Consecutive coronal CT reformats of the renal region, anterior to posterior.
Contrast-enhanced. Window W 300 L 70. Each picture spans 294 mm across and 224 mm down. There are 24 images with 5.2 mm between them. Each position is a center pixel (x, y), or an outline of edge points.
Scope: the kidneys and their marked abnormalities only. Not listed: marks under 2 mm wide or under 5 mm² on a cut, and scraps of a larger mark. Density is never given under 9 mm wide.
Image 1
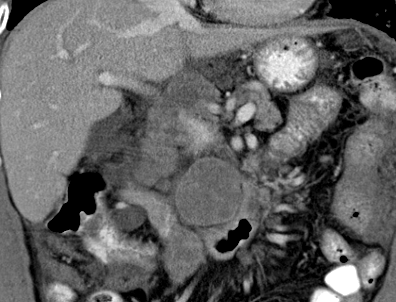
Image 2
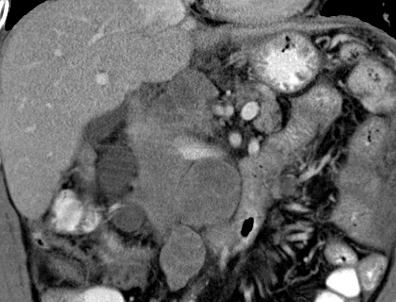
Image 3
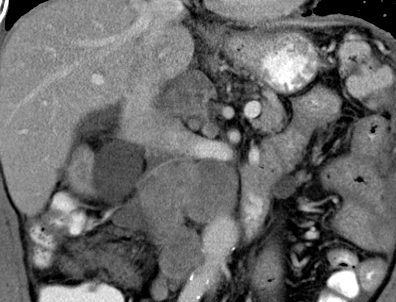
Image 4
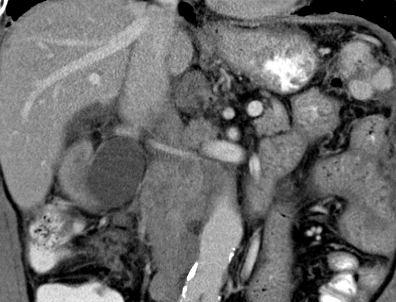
The right kidney comes into view on image 2. On image 2, right kidney center (86, 164). Images 1 to 4: no focal lesion recorded.
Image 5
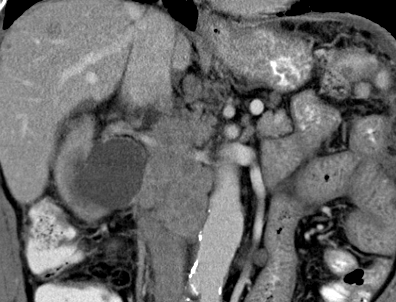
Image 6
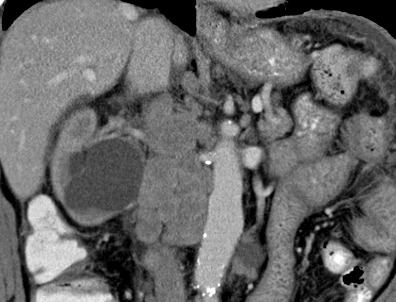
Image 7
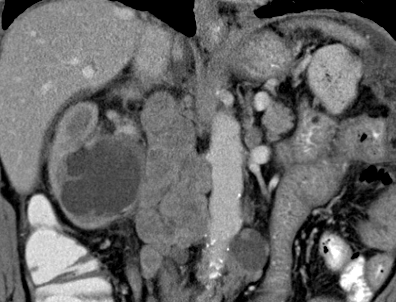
On image 5, right kidney center (80, 170).
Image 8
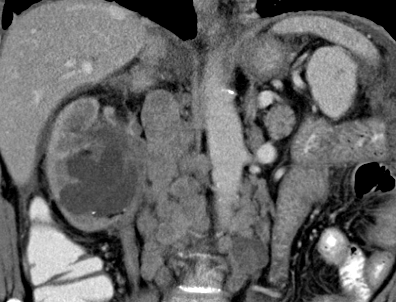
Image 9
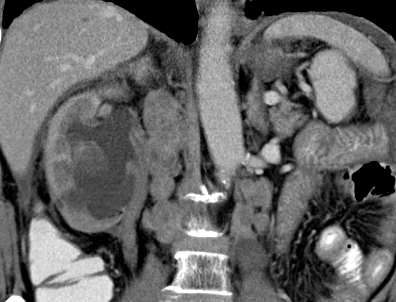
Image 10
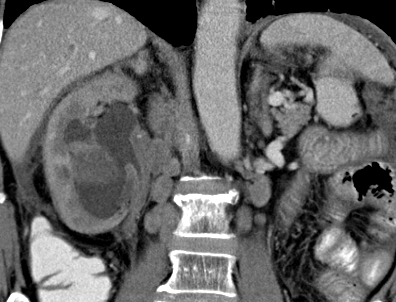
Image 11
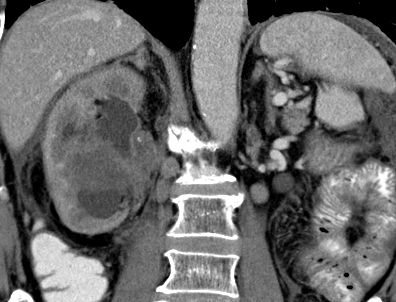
On image 11, right kidney outline (117, 64) (132, 71) (140, 79) (146, 96) (145, 100) (139, 104) (140, 108) (132, 108) (132, 105) (129, 102) (121, 100) (116, 96) (99, 98) (94, 102) (93, 107) (88, 115) (88, 121) (90, 124) (86, 131) (73, 137) (62, 137) (55, 139) (53, 141) (53, 151) (51, 156) (54, 159) (65, 163) (65, 173) (75, 182) (73, 185) (75, 188) (87, 191) (78, 195) (75, 198) (78, 205) (84, 210) (87, 216) (104, 218) (115, 212) (123, 205) (126, 205) (129, 209) (125, 220) (112, 231) (100, 232) (97, 234) (79, 234) (72, 231) (64, 223) (54, 202) (55, 202) (51, 198) (49, 191) (49, 182) (46, 176) (46, 168) (43, 162) (40, 137) (44, 121) (57, 99) (77, 81) (100, 69). The right kidney has a focal lesion of 6 x 3 mm, seen on image 9, center (60, 205). Another focal lesion on the right continues beyond image 11. The left kidney shows a focal lesion that goes on past image 11.
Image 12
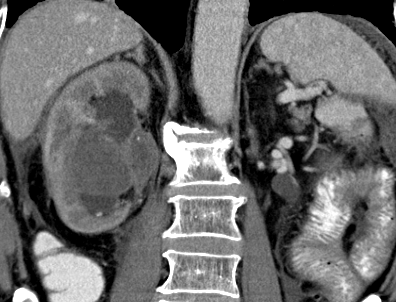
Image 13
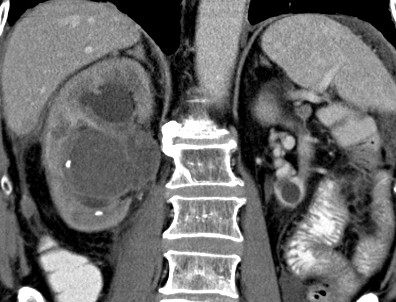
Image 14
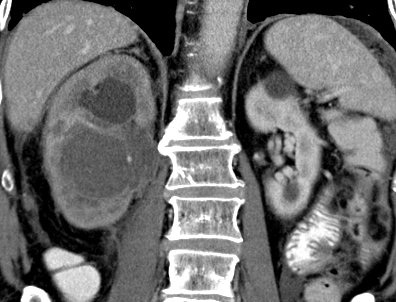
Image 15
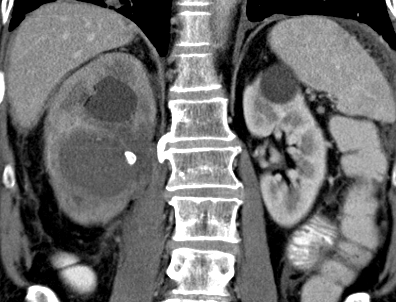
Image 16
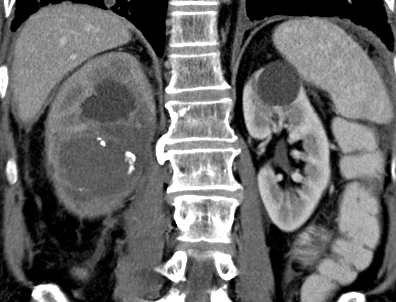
Left kidney: first seen on image 13. On image 12, right kidney outline (114, 60) (119, 60) (133, 65) (146, 79) (152, 97) (147, 104) (147, 109) (142, 111) (135, 109) (129, 100) (129, 97) (123, 93) (111, 91) (105, 94) (95, 95) (90, 99) (88, 103) (88, 113) (90, 116) (96, 118) (99, 125) (80, 126) (67, 135) (58, 138) (53, 142) (50, 153) (50, 156) (52, 159) (61, 164) (62, 172) (69, 183) (67, 185) (69, 188) (97, 194) (83, 196) (80, 198) (81, 203) (92, 216) (105, 215) (119, 201) (126, 200) (130, 203) (129, 215) (127, 216) (125, 221) (117, 228) (114, 228) (109, 231) (98, 232) (95, 234) (85, 234) (74, 231) (64, 222) (60, 216) (55, 201) (51, 197) (47, 173) (43, 162) (43, 153) (40, 136) (44, 118) (48, 112) (51, 102) (65, 87) (74, 79) (95, 67). 25 x 17 mm focal lesion of the left kidney, anterior lower third, seen from image 11 to 14; on image 12 it is at center (285, 188); attenuation near 10 HU, close to water in density. The right kidney shows a focal lesion that goes on past image 16. Another focal lesion on the left continues beyond image 16.
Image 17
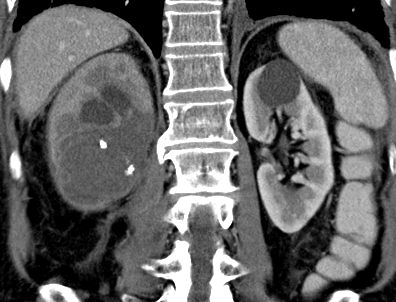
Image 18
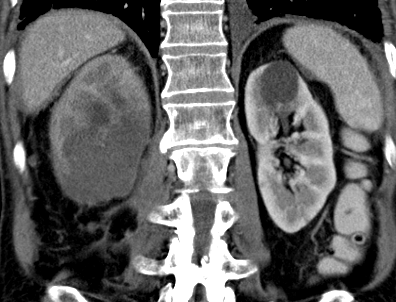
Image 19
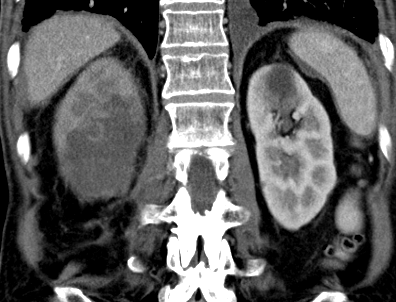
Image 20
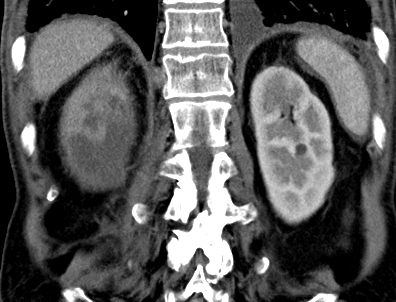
Image 20: right kidney outline (97, 70) (104, 73) (116, 74) (128, 81) (136, 96) (136, 100) (132, 104) (133, 109) (136, 115) (124, 114) (87, 117) (77, 127) (72, 146) (66, 151) (60, 142) (62, 138) (61, 133) (63, 128) (63, 120) (59, 117) (59, 114) (65, 109) (67, 103) (76, 94) (82, 83) (86, 79) (91, 78) and left kidney center (292, 144). Focal lesion of the left kidney, lateral lower third, on image 18 at center (307, 220). The left kidney has a focal lesion of 6 x 5 mm, medial part, at the junction of the lower third and middle third, on image 19 at center (262, 184). Focal lesion of the left kidney, anterior upper third, 37 x 33 mm, seen from image 13 to 19; on image 17 it is at outline (278, 58) (285, 59) (294, 65) (301, 79) (302, 88) (296, 100) (287, 104) (270, 107) (260, 102) (254, 93) (258, 88) (257, 80) (264, 66) (268, 62); average density 10 HU, near water density, lower than the kidney tissue beside it (about 85 HU). Focal lesion of the left kidney, middle third, on image 20 at center (301, 152). The right kidney shows a focal lesion that goes on past image 20.
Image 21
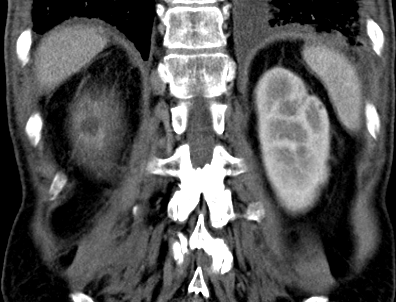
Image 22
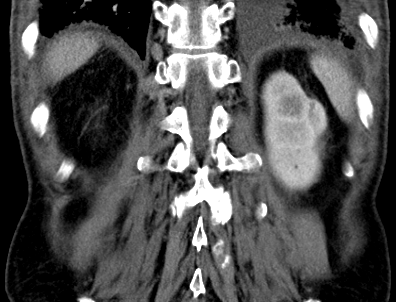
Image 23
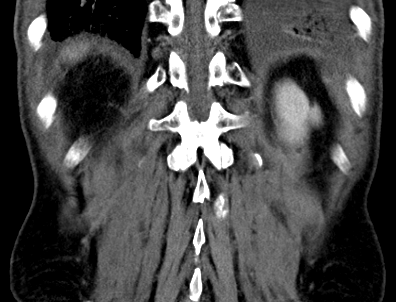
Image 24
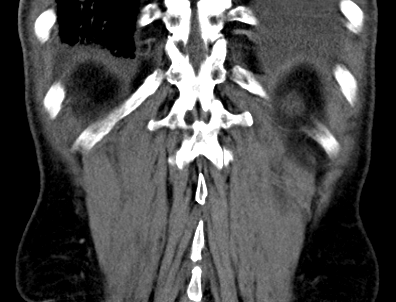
On image 23, left kidney center (298, 124). The right kidney has a focal lesion of 86 x 74 mm, seen from image 8 to 21; on image 16 it is at outline (140, 112) (152, 114) (155, 126) (151, 136) (152, 144) (150, 151) (152, 157) (148, 166) (149, 175) (144, 184) (141, 186) (136, 186) (134, 189) (122, 194) (98, 195) (88, 200) (77, 200) (66, 194) (62, 189) (63, 175) (58, 164) (52, 156) (54, 149) (62, 142) (59, 139) (59, 126) (76, 125) (82, 123) (114, 122) (120, 119) (133, 117); average density 35 HU, partly over 300 HU. 5 x 3 mm focal lesion of the left kidney, posterolateral part, at the junction of the middle third and upper third, on image 21 at center (320, 107). Left renal focal lesion, posterior middle third, seen on image 23, center (299, 151). The left kidney has a focal lesion of 7 x 6 mm, posterolateral upper third, on image 23 at center (312, 105). The right kidney ends on image 21. The left kidney ends on image 23.
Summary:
Right kidney: about 240 mL of kidney tissue, two marked focal lesions.
The left kidney measures about 12.5 cm from pole to pole (tissue volume about 200 mL), with eight marked focal lesions seen on these images.